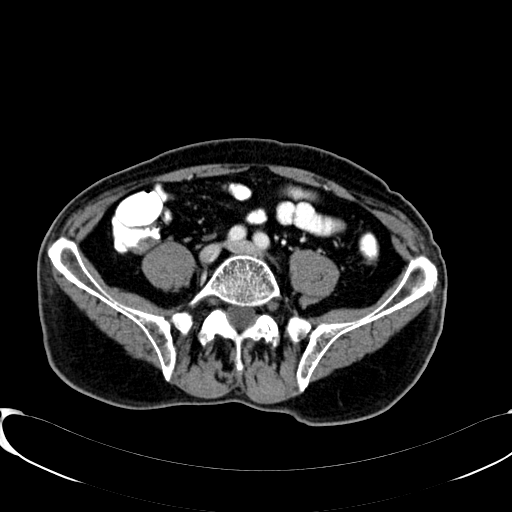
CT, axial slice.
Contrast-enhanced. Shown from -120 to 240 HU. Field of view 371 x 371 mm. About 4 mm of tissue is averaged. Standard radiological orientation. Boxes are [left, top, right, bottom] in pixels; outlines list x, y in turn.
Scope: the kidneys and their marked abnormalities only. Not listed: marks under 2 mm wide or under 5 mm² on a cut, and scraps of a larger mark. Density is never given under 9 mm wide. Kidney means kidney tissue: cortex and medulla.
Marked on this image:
The slice lies below the level of the kidneys, by about 7 cm; no kidney tissue is cut.